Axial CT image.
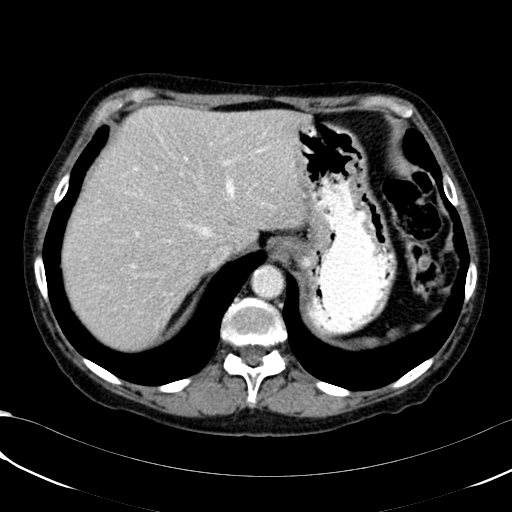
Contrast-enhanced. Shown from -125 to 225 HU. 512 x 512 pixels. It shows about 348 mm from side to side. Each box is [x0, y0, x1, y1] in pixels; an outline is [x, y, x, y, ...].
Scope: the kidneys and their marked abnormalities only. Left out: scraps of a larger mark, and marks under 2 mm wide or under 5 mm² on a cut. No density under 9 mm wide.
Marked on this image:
No kidney is on this slice, which lies less than 3 cm above the level of the kidneys.